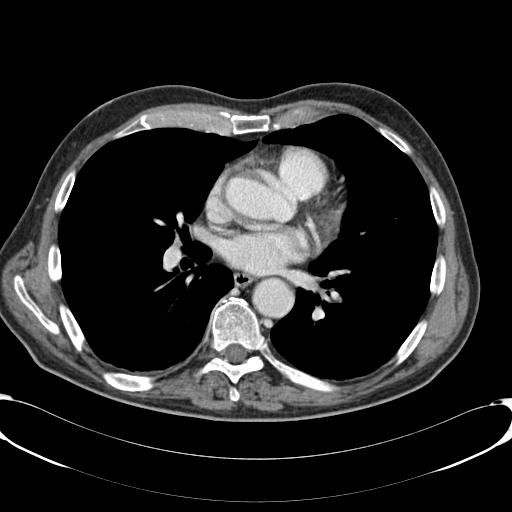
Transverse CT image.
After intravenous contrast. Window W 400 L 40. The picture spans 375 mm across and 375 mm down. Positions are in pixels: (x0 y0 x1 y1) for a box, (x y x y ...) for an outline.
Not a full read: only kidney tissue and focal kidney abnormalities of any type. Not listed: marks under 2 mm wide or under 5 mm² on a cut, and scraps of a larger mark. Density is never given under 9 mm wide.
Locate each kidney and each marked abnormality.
This slice is about 12 cm above the level of the kidneys and shows no kidney.